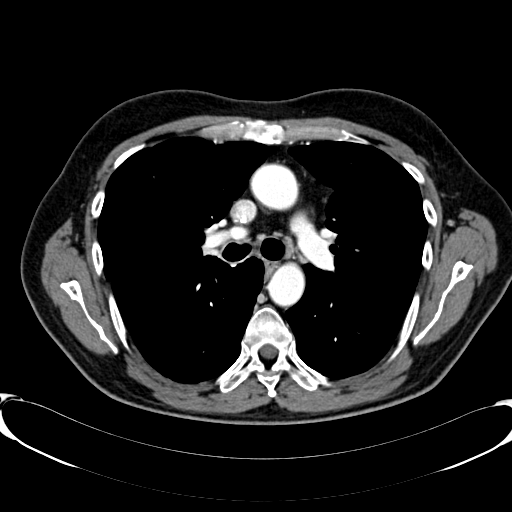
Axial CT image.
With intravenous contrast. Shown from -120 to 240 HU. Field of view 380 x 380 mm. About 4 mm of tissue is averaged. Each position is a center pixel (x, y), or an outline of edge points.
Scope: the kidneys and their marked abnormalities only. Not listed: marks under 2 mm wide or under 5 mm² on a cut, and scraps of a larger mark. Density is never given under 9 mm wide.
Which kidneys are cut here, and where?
This slice is roughly 20 cm above the level of the kidneys and shows no kidney.
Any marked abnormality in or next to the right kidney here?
No.
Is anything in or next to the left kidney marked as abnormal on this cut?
No.